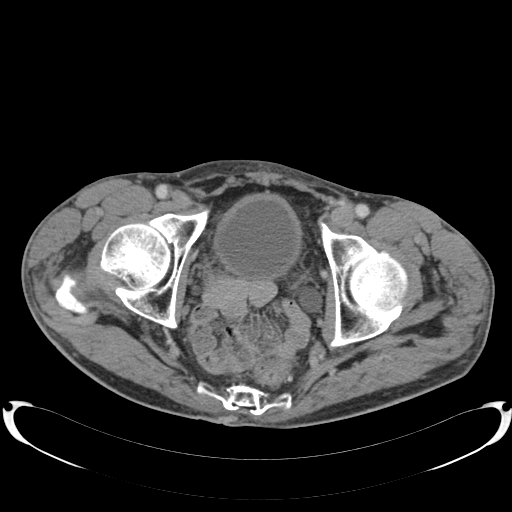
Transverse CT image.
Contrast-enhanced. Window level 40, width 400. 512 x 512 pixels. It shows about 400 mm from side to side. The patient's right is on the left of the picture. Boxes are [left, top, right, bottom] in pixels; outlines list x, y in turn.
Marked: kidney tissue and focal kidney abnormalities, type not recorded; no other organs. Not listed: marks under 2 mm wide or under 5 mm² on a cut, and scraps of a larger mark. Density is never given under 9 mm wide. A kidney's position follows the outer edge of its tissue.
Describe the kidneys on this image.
No kidney is on this slice, which lies roughly 13 cm below the level of the kidneys.